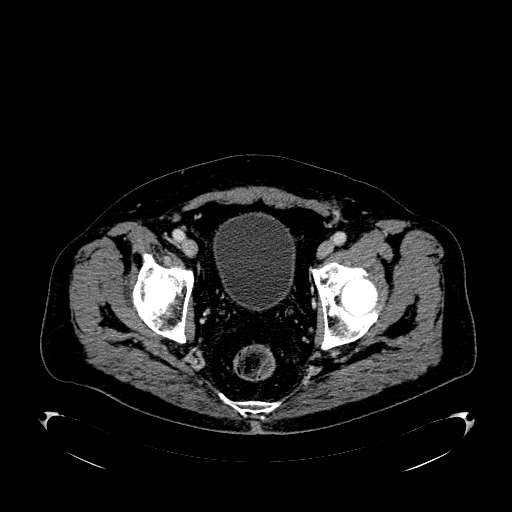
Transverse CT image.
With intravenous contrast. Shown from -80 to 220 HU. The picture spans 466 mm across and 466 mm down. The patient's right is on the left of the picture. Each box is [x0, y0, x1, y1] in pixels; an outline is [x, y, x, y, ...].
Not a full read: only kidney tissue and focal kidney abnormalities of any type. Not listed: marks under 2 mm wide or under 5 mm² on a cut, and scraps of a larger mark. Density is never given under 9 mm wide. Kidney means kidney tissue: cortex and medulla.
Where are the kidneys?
The slice lies below the level of the kidneys, by about 18 cm; no kidney tissue is cut.
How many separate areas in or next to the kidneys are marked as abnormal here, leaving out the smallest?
None.